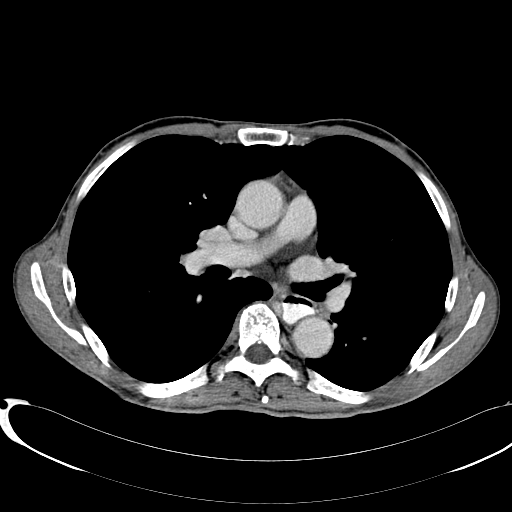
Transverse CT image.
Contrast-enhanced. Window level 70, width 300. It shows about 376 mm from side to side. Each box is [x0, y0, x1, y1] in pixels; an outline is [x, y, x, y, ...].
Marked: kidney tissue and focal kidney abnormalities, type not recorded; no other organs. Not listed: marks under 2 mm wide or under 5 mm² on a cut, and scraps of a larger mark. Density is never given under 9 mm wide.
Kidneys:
No kidney is on this slice, which lies roughly 13 cm above the level of the kidneys.